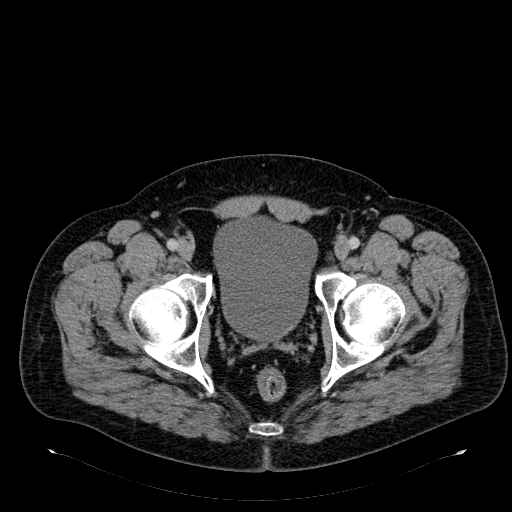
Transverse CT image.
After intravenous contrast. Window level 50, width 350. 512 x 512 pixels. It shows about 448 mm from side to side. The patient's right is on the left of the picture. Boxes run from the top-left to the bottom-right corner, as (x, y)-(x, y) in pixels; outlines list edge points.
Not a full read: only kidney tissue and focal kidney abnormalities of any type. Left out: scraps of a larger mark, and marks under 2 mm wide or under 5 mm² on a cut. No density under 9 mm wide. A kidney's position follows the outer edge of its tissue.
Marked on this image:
This slice is about 21 cm below the level of the kidneys and shows no kidney.